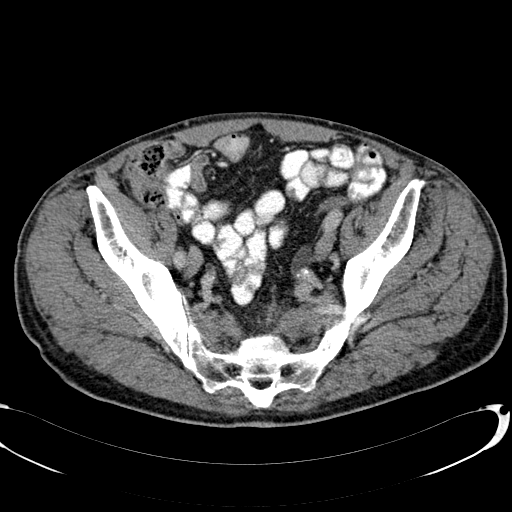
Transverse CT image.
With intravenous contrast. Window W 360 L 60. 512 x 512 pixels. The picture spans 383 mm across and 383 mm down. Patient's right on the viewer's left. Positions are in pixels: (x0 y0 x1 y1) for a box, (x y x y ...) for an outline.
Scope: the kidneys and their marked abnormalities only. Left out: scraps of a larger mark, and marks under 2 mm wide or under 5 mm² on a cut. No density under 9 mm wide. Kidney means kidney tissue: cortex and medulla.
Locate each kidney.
The slice lies below the level of the kidneys, by about 5 cm; no kidney tissue is cut.
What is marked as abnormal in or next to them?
None.